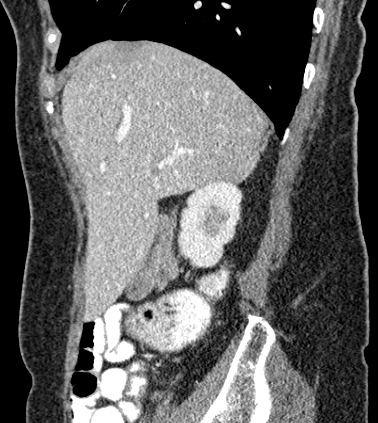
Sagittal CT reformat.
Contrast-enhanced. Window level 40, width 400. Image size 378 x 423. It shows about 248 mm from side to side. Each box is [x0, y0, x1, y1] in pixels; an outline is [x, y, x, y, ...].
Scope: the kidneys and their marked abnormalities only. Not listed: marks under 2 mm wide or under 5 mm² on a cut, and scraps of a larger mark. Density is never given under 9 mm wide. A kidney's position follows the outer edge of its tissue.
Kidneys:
Right kidney tissue: outline [218, 180, 233, 183, 238, 188, 241, 193, 240, 205, 242, 211, 240, 214, 238, 225, 233, 233, 234, 236, 226, 245, 220, 261, 212, 268, 197, 269, 183, 253, 179, 245, 181, 215, 187, 203, 188, 197, 193, 192, 208, 183].
The right kidney shows no marked focal abnormality here.